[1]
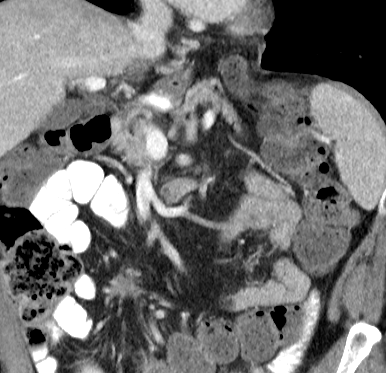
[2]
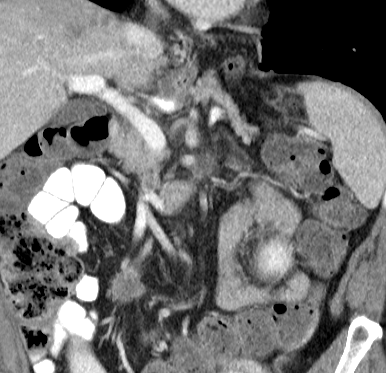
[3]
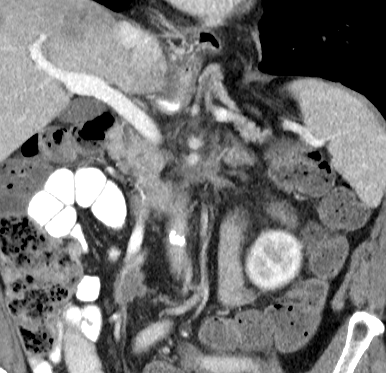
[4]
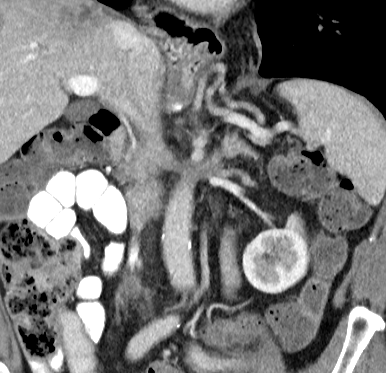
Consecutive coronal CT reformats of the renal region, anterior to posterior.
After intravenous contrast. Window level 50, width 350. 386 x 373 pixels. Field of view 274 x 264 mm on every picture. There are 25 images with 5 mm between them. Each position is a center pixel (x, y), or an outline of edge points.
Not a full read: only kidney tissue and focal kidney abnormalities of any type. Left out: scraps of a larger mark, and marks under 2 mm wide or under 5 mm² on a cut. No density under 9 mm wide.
The left kidney comes into view on image 2. Image 4: left kidney center (275, 255). Images 1 to 4: no abnormality recorded.
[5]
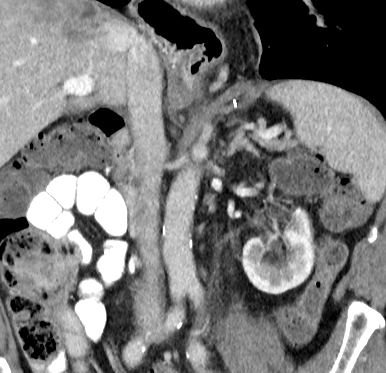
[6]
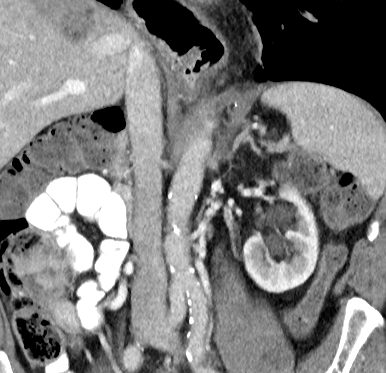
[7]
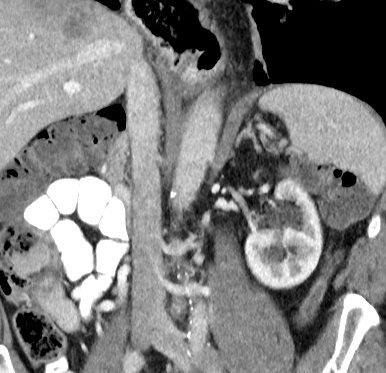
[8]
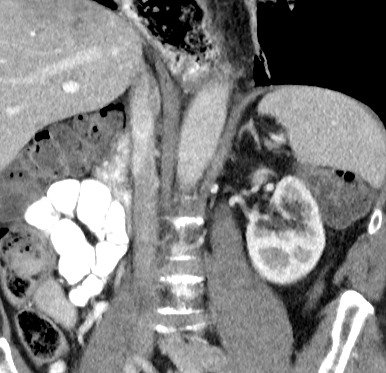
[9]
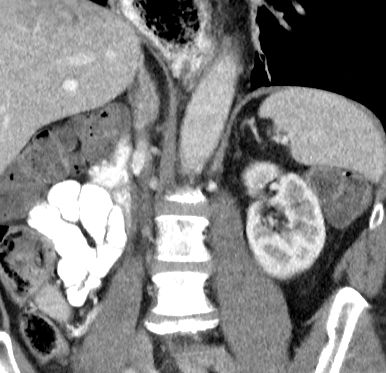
Image 5: left kidney center (278, 252). Images 5 to 9: no abnormality recorded.
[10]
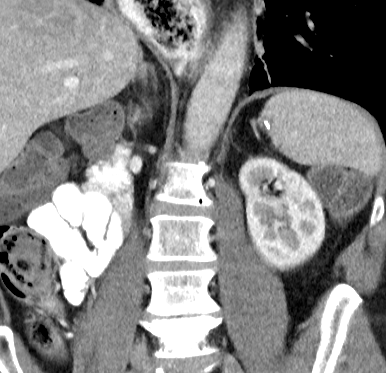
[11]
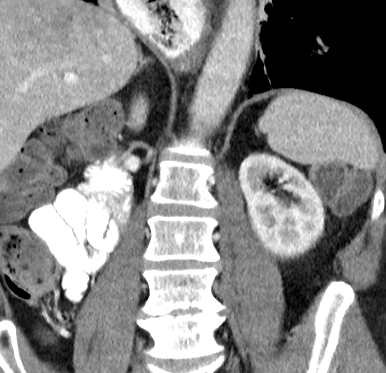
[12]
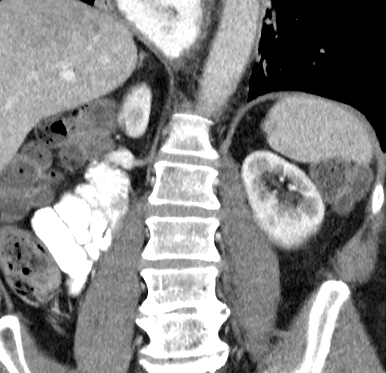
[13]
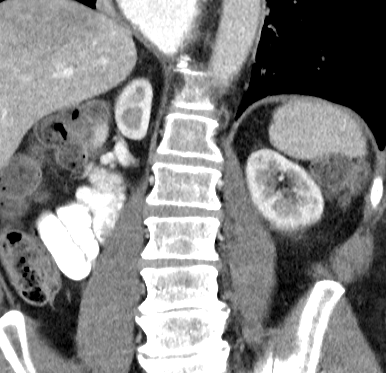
Right kidney: first seen on image 11. On image 11, right kidney center (138, 114) and left kidney center (281, 206). Images 10 to 13: no abnormality recorded.
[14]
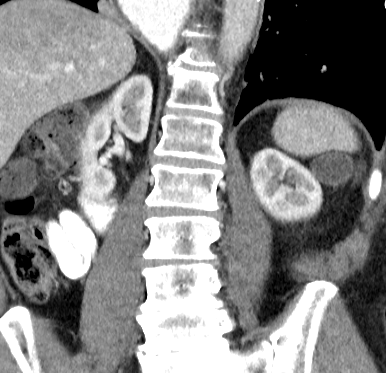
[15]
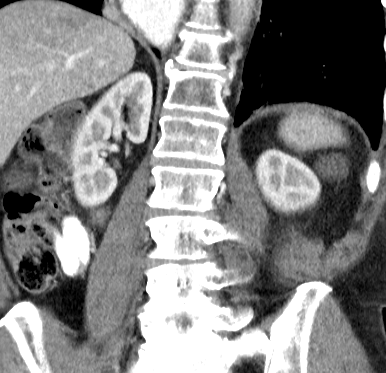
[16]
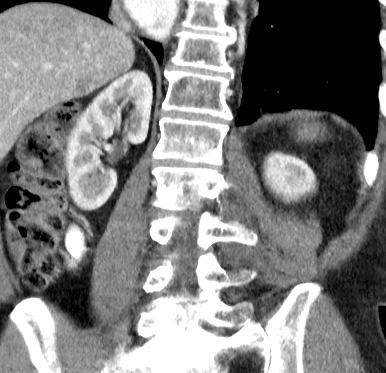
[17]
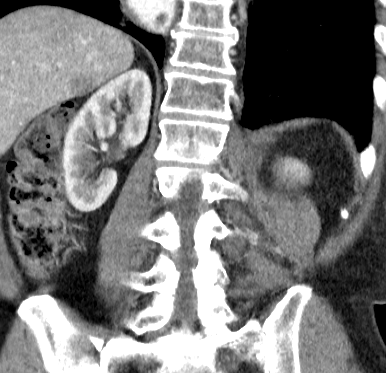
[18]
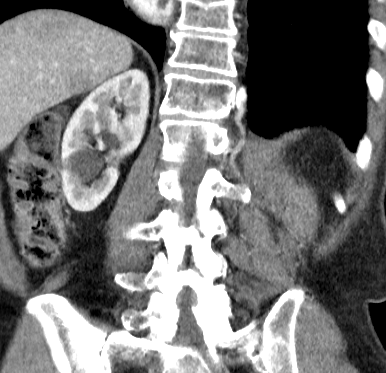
On image 15, right kidney center (113, 139) and left kidney center (288, 180). The right kidney shows an abnormality that goes on past image 18. Left kidney: last seen on image 17.
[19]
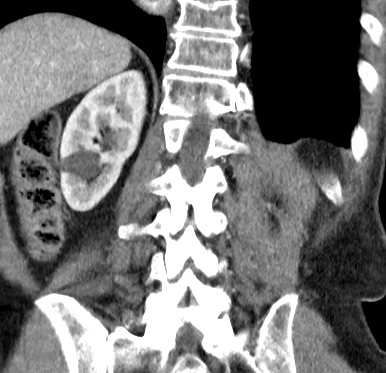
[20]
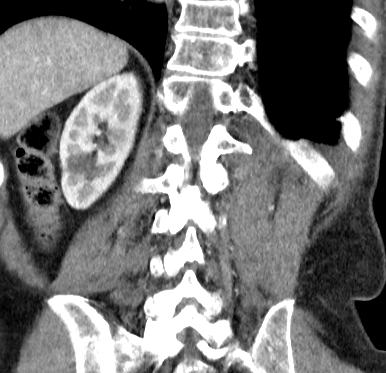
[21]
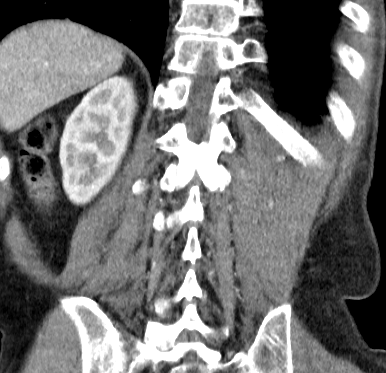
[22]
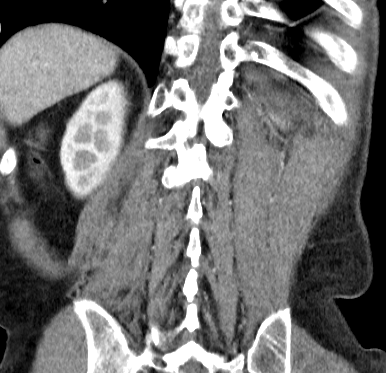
Image 21: right kidney center (97, 140). 31 x 29 mm abnormality of the right kidney, at the junction of the lower pole and mid portion, seen from image 16 to 22; on image 18 it is at outline (87, 142) (90, 142) (94, 147) (97, 146) (101, 150) (98, 153) (97, 152) (95, 153) (98, 155) (97, 158) (99, 160) (100, 159) (106, 160) (102, 166) (98, 175) (96, 176) (98, 180) (91, 186) (84, 185) (82, 183) (81, 178) (77, 177) (74, 174) (64, 169) (64, 165) (66, 164) (67, 159) (70, 155) (75, 152) (82, 144) (85, 144); about 20 HU inside, lower than the kidney tissue beside it (about 110 HU).
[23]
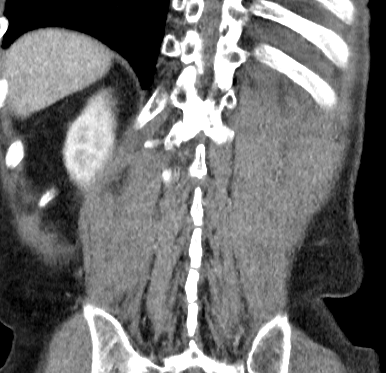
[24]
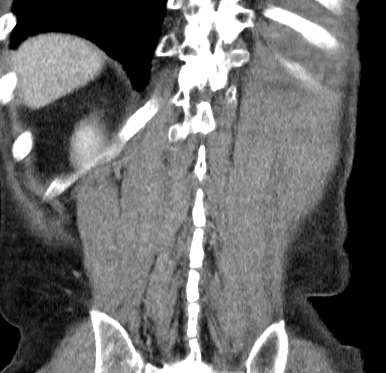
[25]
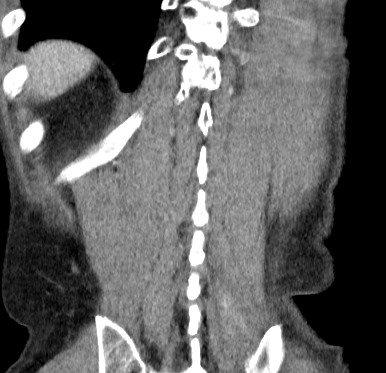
The right kidney ends on image 24.
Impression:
Right kidney: about 11 cm long, about 150 mL of kidney tissue, one marked abnormality.
Left kidney: about 12 cm long, about 150 mL of kidney tissue, no marked abnormalities.